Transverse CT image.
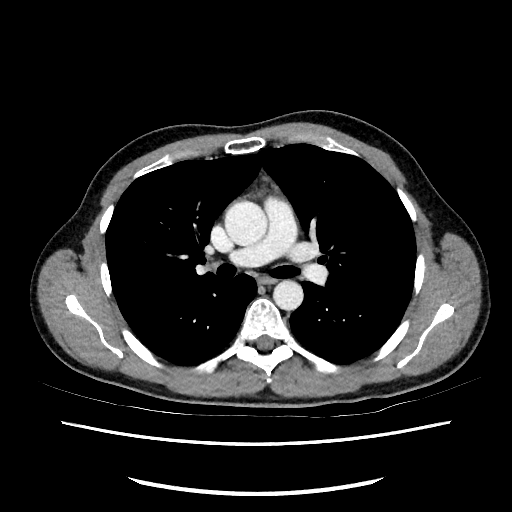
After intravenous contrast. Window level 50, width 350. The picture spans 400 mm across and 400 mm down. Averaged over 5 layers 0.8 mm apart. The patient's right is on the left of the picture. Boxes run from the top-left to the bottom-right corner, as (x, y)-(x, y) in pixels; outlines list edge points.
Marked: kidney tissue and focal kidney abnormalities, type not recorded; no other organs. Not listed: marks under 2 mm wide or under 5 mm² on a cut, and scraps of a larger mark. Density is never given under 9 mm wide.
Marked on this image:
The slice lies above the level of the kidneys, by roughly 17 cm; no kidney tissue is cut.